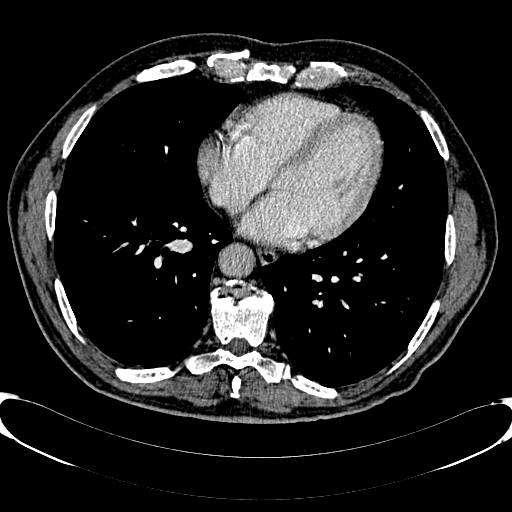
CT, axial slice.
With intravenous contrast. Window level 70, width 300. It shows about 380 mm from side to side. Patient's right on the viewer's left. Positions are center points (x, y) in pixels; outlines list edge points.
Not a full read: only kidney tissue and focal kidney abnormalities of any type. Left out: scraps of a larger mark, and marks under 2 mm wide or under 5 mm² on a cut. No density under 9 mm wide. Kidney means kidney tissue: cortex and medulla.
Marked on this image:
The slice lies above the level of the kidneys, by roughly 9 cm; no kidney tissue is cut.